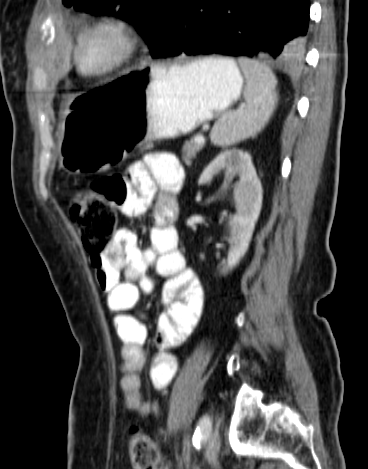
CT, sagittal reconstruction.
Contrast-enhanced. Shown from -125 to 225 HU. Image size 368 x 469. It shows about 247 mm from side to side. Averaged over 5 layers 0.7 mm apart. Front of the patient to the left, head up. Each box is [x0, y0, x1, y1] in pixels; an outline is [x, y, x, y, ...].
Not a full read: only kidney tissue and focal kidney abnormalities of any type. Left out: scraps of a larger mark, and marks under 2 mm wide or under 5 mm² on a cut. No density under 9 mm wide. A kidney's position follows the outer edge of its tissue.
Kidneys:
Left kidney tissue: outline [228, 147, 238, 147, 241, 150, 250, 154, 256, 173, 262, 185, 262, 204, 259, 217, 246, 253, 233, 269, 230, 271, 223, 271, 223, 262, 226, 260, 229, 251, 229, 237, 232, 235, 230, 232, 229, 221, 232, 217, 234, 206, 234, 191, 238, 182, 238, 179, 236, 177, 226, 176, 226, 170, 224, 170, 217, 175, 208, 185, 200, 185, 200, 178, 207, 166].
Abnormality of the left kidney, at [226, 230, 233, 237]; seen only at its margin on this cut. Abnormality of the left kidney, at [231, 155, 236, 165]; seen only at its margin on this cut.